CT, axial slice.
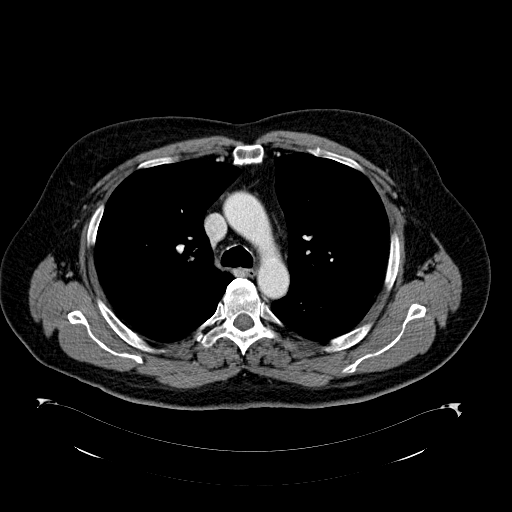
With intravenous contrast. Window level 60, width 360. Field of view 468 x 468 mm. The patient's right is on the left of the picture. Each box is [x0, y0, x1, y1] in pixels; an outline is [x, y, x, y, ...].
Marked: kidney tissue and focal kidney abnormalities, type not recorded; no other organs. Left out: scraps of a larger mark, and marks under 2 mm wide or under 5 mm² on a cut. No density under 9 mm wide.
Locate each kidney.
This slice is roughly 18 cm above the level of the kidneys and shows no kidney.
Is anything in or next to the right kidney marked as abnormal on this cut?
No.
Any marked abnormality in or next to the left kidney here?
No.